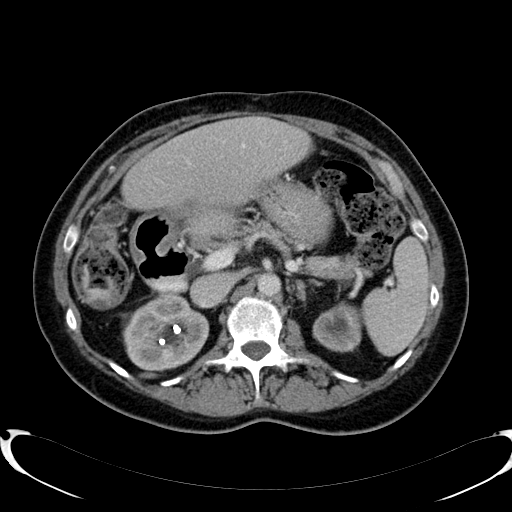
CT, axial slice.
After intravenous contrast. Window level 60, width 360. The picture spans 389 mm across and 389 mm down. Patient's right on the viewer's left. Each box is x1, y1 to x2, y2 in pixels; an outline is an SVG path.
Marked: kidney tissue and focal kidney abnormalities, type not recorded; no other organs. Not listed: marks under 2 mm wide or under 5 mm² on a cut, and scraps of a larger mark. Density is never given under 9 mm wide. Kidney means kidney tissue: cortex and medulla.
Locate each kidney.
Right kidney x1=122 y1=294 x2=211 y2=373. The left renal parenchyma is at x1=311 y1=303 x2=363 y2=354, cut through its upper third.
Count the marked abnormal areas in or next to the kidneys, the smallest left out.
None.
No abnormality is recorded in either kidney on this cut.